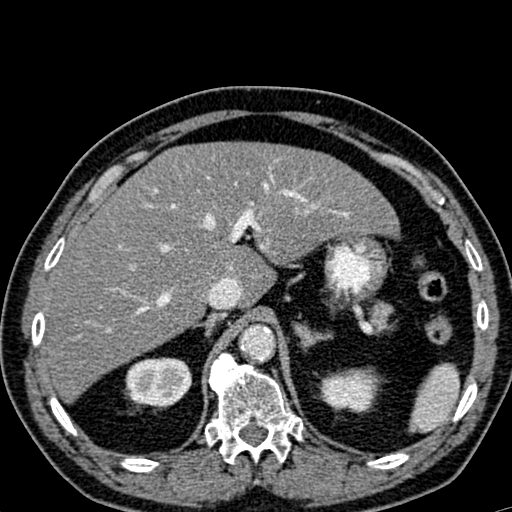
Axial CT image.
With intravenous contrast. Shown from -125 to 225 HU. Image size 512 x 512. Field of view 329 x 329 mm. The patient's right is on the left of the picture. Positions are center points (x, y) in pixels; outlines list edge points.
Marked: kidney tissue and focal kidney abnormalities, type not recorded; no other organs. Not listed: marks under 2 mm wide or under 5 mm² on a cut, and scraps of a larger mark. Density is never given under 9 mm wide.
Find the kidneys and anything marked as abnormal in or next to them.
Right kidney tissue: outline (158, 359) (171, 360) (185, 365) (191, 374) (191, 382) (189, 388) (174, 403) (170, 405) (155, 406) (151, 405) (153, 403) (152, 403) (139, 403) (134, 401) (125, 386) (125, 376) (127, 370) (141, 362); the slice crosses its upper pole. Left kidney tissue: outline (352, 373) (365, 373) (370, 374) (372, 376) (376, 384) (376, 394) (371, 401) (372, 402) (374, 403) (371, 403) (363, 410) (352, 410) (344, 407) (333, 407) (327, 404) (322, 397) (322, 388) (324, 383) (334, 375) (345, 375), cut through its upper pole.
No abnormality is recorded in either kidney on this cut.